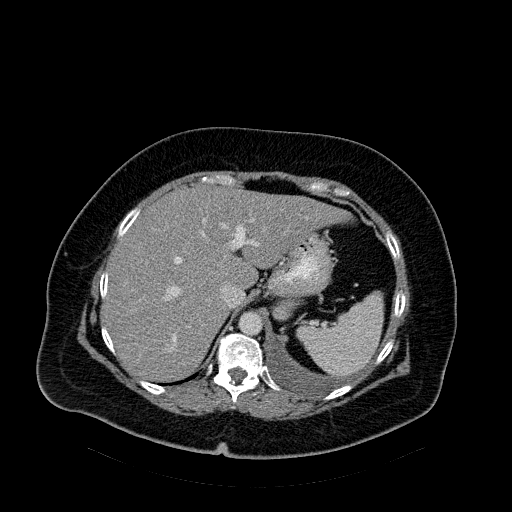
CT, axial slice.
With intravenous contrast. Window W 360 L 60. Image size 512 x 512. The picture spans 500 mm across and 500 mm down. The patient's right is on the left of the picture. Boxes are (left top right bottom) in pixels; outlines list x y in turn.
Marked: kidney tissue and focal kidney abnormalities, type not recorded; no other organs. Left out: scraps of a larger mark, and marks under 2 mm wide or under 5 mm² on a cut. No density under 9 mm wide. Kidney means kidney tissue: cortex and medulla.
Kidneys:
This slice is roughly 3 cm above the level of the kidneys and shows no kidney.